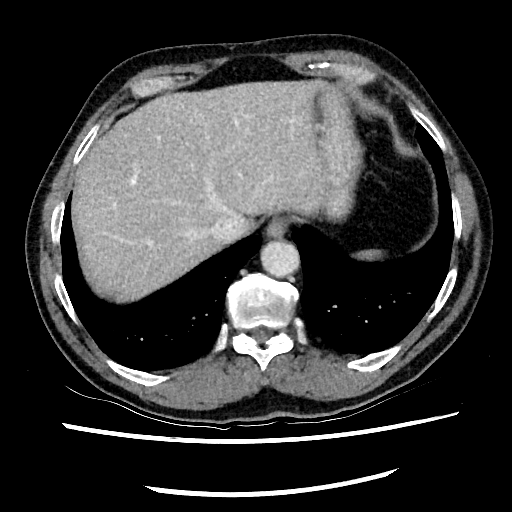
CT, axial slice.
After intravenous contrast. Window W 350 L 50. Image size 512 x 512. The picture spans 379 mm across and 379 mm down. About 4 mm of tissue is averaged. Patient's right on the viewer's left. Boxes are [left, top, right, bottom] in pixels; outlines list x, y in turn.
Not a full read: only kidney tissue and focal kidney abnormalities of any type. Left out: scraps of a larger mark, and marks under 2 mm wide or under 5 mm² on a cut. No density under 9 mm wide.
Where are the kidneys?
This slice is roughly 5 cm above the level of the kidneys and shows no kidney.
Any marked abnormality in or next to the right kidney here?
No.
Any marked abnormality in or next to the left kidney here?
No.